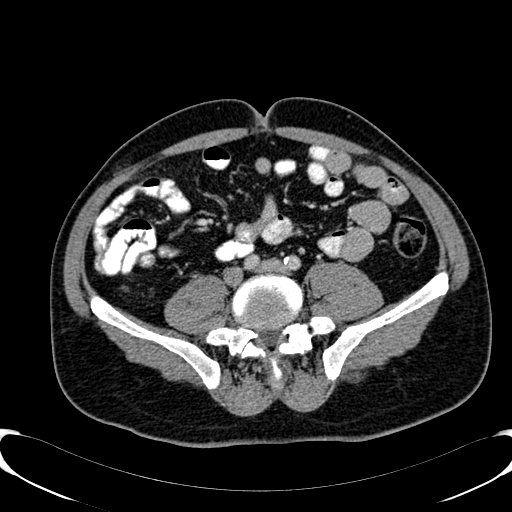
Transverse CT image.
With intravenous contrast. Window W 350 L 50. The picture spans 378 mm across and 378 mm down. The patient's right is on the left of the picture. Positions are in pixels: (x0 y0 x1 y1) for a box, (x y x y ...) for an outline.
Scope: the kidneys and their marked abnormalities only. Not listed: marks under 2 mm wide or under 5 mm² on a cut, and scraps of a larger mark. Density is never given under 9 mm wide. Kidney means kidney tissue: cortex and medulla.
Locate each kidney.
The slice lies below the level of the kidney, by less than 3 cm; no kidney tissue is cut.
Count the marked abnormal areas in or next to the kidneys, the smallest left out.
None.